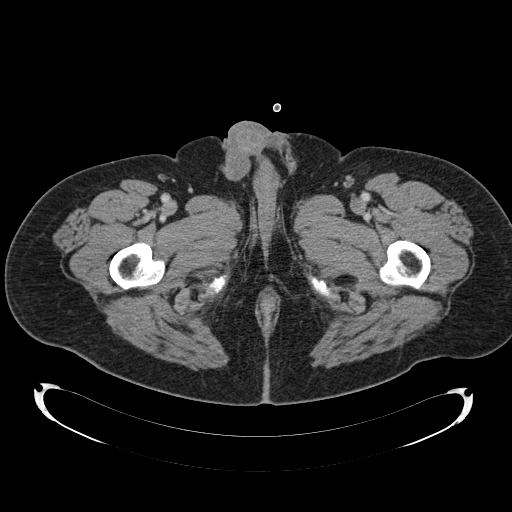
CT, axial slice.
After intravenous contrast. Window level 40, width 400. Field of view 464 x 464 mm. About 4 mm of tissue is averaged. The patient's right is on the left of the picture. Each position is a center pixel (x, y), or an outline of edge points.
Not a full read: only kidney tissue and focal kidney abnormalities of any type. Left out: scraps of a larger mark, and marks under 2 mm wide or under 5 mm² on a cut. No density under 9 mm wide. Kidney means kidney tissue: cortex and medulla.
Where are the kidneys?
This slice is about 26 cm below the level of the kidneys and shows no kidney.
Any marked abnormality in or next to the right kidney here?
No.
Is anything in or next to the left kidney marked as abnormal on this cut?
No.